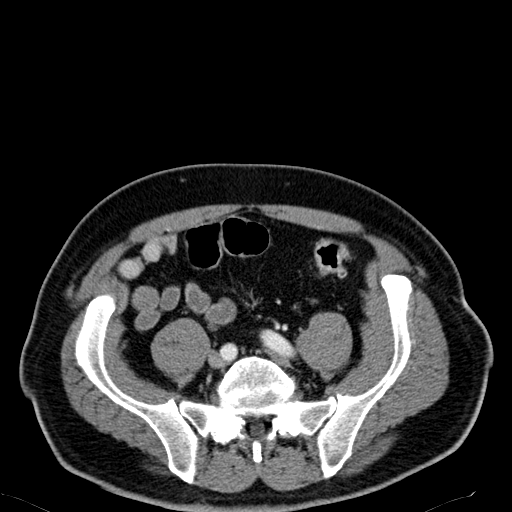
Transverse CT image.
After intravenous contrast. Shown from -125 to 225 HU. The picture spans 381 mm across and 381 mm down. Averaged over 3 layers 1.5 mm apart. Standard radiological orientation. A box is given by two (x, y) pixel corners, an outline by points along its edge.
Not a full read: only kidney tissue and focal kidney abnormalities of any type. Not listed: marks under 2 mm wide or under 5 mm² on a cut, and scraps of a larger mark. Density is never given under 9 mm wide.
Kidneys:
The slice lies below the level of the kidneys, by about 9 cm; no kidney tissue is cut.